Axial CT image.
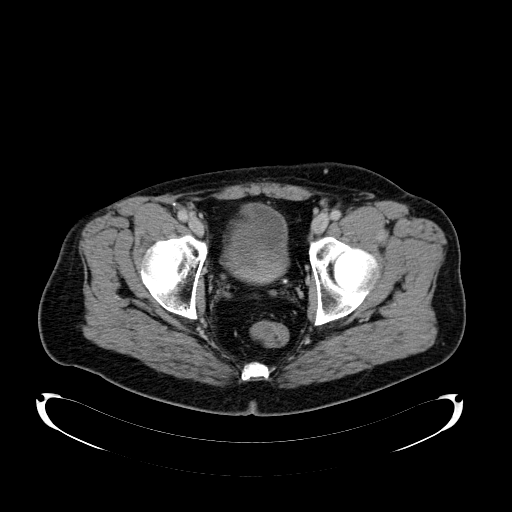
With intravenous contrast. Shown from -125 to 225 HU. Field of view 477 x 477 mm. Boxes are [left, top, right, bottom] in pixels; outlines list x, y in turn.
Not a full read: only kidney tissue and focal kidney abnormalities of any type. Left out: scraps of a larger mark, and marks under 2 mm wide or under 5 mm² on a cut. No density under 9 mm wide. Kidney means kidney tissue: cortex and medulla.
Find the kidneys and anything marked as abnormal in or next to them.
This slice is about 18 cm below the level of the kidneys and shows no kidney.